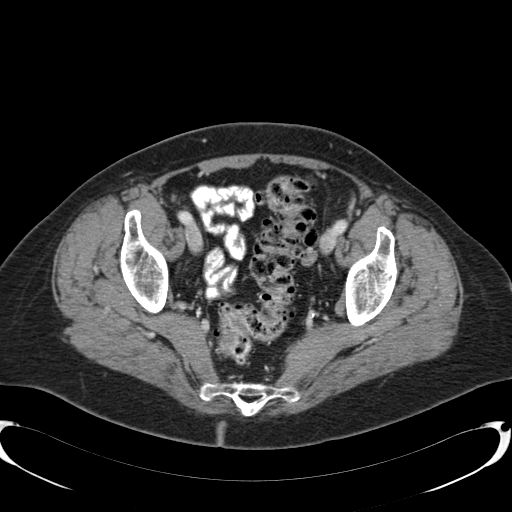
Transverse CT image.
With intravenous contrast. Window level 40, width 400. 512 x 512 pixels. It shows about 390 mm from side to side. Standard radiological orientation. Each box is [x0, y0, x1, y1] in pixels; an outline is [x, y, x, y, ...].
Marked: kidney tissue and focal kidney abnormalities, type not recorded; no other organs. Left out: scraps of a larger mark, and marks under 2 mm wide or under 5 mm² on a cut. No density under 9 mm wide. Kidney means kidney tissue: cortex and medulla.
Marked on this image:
The slice lies below the level of the kidney, by about 12 cm; no kidney tissue is cut.